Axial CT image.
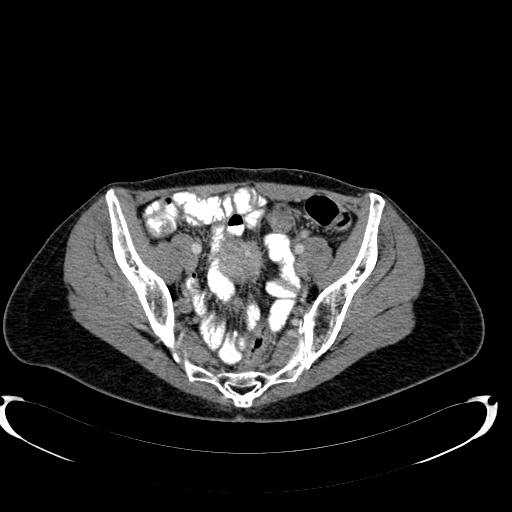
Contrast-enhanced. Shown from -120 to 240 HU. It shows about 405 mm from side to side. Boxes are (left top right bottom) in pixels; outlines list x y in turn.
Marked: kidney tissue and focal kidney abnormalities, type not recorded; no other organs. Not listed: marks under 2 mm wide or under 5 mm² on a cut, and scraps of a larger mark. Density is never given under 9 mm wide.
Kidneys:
No kidney is on this slice, which lies about 11 cm below the level of the kidney.